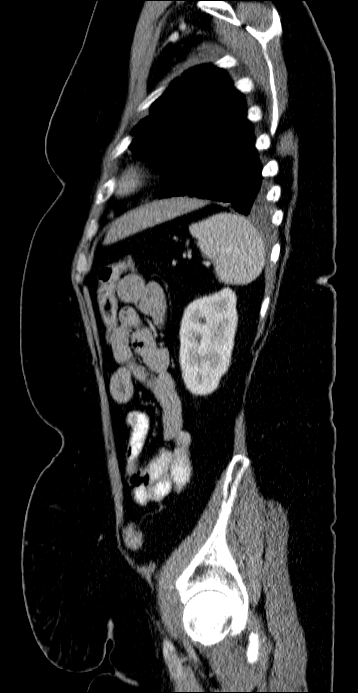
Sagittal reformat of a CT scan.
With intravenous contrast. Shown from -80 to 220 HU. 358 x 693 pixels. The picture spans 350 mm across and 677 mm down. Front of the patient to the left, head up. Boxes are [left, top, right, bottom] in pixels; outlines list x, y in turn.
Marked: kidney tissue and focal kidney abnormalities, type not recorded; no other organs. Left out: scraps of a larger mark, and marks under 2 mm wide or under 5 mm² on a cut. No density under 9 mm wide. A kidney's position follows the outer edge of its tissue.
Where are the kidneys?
Left kidney [178, 287, 239, 397].
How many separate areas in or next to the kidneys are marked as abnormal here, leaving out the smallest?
None.
The left kidney shows no marked abnormality here.